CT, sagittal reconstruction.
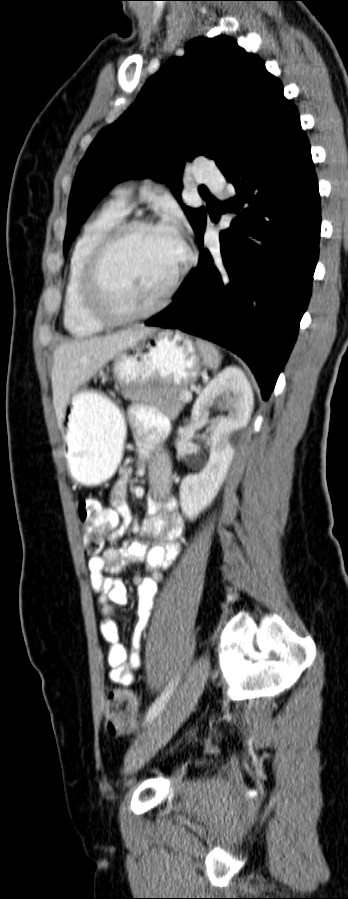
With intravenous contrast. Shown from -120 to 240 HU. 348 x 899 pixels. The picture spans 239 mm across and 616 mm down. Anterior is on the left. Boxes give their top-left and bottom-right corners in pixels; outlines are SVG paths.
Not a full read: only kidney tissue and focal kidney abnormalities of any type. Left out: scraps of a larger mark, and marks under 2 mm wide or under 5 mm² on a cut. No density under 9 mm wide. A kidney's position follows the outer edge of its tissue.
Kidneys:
Left kidney tissue: outline M232 365L239 367L248 377L252 384L254 390V410L247 426L235 429L228 434V443L232 447L234 456L232 461L227 466L218 493L207 508H205L193 520H189L184 516L180 507L181 484L187 475H197L205 467V464L210 454V422L207 420H197L192 412V407L196 399L208 383L217 376L223 369Z.
- The left kidney has a focal lesion of 18 x 11 mm, posterior part, at x1=226 y1=426 x2=248 y2=451; mean about 15 HU, hypodense to the adjacent parenchyma (160 HU).